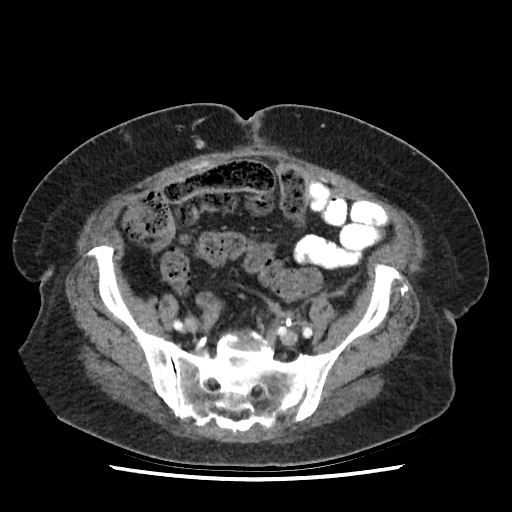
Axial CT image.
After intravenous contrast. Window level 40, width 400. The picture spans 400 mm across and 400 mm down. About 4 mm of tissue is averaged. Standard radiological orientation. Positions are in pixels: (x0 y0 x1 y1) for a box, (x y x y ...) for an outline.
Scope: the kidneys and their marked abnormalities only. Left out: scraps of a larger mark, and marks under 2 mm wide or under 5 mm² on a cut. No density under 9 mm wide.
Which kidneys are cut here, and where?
This slice is about 7 cm below the level of the kidneys and shows no kidney.
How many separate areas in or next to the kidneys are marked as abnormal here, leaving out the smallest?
None.